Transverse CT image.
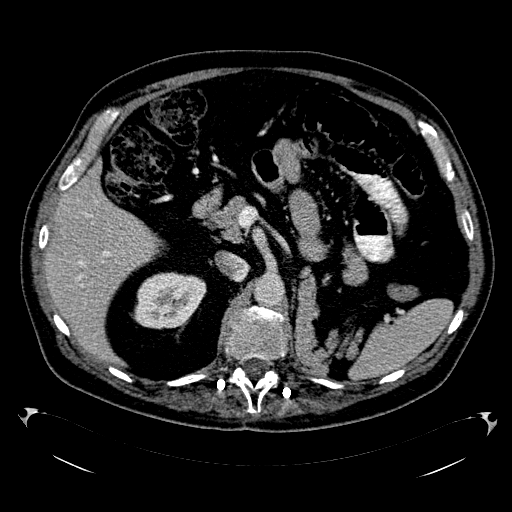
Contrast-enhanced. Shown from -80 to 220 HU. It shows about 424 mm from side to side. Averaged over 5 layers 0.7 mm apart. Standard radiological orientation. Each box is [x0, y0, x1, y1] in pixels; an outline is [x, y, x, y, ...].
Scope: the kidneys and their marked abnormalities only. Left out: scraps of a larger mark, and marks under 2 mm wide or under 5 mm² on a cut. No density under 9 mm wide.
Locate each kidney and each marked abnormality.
Right kidney [133, 272, 207, 331]; the slice crosses its upper third. No left kidney on this image.
No focal abnormality is marked in the right kidney on this image.